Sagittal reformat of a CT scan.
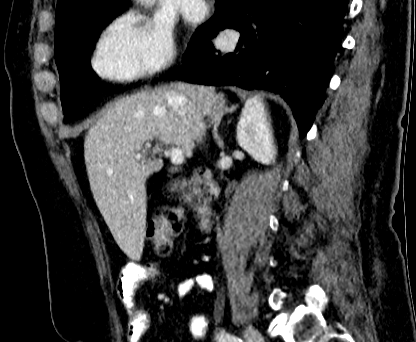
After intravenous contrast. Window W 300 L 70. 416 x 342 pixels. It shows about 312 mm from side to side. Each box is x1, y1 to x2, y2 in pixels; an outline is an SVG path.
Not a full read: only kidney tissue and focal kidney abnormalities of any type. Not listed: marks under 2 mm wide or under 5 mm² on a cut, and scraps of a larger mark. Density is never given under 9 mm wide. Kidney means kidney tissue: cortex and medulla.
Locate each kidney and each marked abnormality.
The right renal parenchyma is at x1=234 y1=95 x2=279 y2=166.
The right kidney shows no marked focal abnormality here.